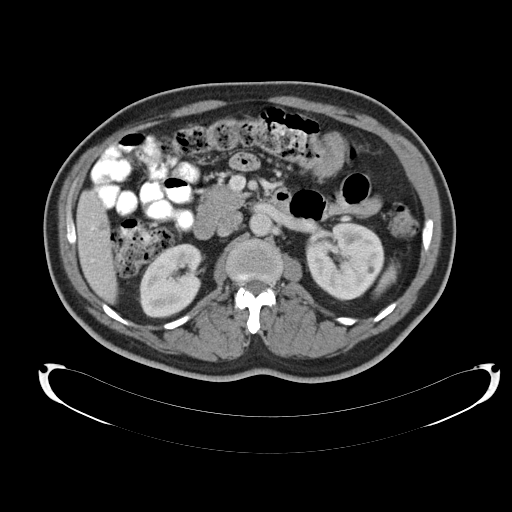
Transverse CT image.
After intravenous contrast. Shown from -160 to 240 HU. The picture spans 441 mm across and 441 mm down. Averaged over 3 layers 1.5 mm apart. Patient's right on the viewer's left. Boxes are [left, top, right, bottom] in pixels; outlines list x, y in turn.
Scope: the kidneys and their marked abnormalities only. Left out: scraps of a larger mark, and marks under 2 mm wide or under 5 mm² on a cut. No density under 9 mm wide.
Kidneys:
Right kidney tissue: [138, 242, 203, 320], at the level of its mid portion. Left kidney tissue: [305, 222, 386, 302].
The left kidney has a focal lesion of 7 by 6 mm, lateral part, at [367, 265, 376, 275].
No focal abnormality is marked in the right kidney on this image.